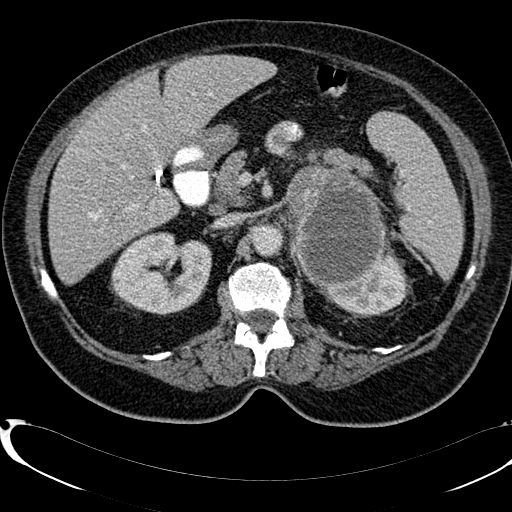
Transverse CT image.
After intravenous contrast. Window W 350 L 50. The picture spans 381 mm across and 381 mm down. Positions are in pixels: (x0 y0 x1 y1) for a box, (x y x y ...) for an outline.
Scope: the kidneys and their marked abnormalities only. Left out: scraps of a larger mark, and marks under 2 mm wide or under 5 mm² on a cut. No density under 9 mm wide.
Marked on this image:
Right kidney tissue: (110 230 214 316), at the level of its middle third. Left kidney tissue: outline (376 258 390 258 392 261 398 263 399 268 402 270 404 275 404 280 406 281 406 297 404 298 404 300 395 308 388 310 387 312 382 314 375 314 374 316 360 316 359 314 348 312 347 310 335 304 329 297 327 287 331 285 337 285 363 275).
Mass next to the left kidney, 9.0 x 7.1 cm, outline (314 167 330 167 336 169 349 175 359 182 368 190 373 197 376 203 381 224 381 246 379 253 371 267 364 275 338 285 321 283 312 278 303 268 298 257 296 242 298 220 295 208 289 197 288 190 292 180 298 173 304 169); more likely arising from the adrenal gland than from the kidney; about 35 HU inside, hypodense to the adjacent parenchyma (95 HU).
No focal abnormality is marked in the right kidney on this image.